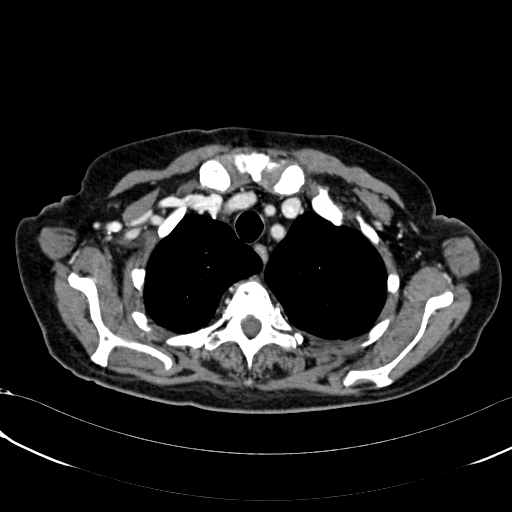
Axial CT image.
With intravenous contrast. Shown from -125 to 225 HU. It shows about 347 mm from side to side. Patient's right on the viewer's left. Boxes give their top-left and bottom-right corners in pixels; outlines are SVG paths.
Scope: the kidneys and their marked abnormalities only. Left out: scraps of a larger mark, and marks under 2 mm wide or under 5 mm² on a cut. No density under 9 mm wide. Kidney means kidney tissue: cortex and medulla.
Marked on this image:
No kidney is on this slice, which lies about 19 cm above the level of the kidneys.